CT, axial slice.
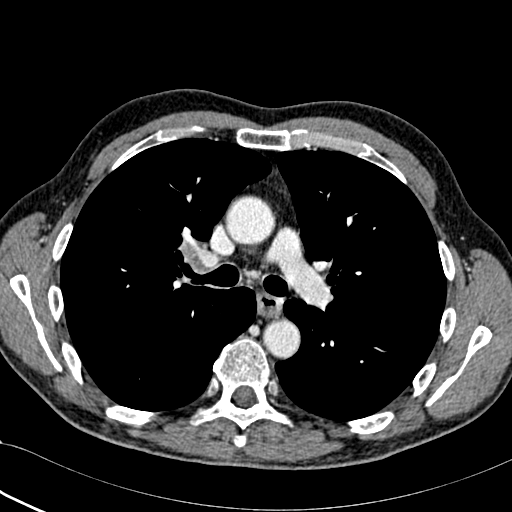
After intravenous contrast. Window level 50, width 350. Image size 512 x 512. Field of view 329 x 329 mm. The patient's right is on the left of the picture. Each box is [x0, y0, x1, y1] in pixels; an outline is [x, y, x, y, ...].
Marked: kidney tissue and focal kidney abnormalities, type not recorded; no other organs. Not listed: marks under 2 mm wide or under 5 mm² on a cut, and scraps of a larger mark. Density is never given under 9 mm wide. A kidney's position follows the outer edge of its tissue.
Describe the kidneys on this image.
This slice is about 16 cm above the level of the kidney and shows no kidney.